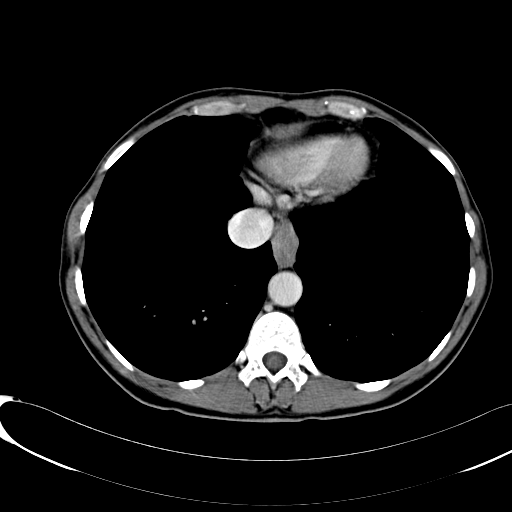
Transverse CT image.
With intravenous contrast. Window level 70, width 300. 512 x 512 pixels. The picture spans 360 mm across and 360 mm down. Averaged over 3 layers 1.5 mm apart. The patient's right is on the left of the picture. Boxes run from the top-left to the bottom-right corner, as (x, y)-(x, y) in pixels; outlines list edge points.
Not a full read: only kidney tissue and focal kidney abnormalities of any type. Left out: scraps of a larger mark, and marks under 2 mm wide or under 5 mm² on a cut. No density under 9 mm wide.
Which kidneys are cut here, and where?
No kidney is on this slice, which lies less than 3 cm above the level of the kidneys.
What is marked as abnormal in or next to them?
None.